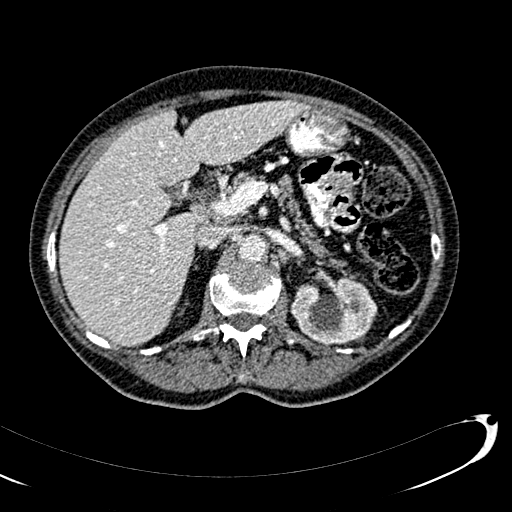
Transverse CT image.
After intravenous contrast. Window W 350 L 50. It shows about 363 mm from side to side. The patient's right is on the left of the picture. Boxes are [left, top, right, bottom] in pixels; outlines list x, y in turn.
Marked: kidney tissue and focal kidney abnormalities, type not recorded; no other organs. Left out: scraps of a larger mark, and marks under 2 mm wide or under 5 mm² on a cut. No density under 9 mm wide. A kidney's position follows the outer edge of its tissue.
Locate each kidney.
The right renal parenchyma is at [174, 303, 187, 318]. Left kidney tissue: [289, 277, 379, 346].
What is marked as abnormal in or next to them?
No lesion is recorded in either kidney on this cut.